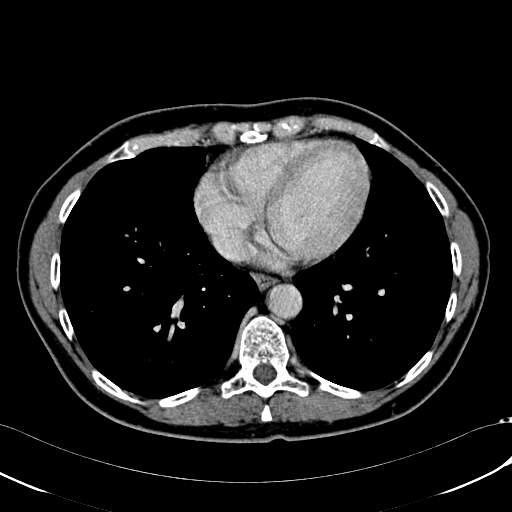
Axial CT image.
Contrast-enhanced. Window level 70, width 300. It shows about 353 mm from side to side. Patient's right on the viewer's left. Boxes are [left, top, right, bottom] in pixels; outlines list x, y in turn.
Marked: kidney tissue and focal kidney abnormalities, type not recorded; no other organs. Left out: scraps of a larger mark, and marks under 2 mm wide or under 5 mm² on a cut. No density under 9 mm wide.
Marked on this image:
The slice lies above the level of the kidneys, by roughly 7 cm; no kidney tissue is cut.